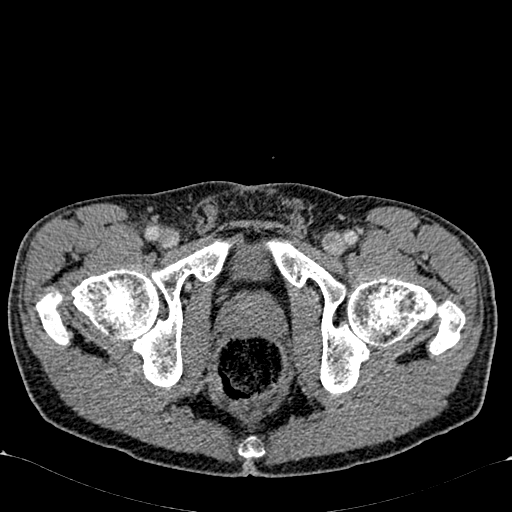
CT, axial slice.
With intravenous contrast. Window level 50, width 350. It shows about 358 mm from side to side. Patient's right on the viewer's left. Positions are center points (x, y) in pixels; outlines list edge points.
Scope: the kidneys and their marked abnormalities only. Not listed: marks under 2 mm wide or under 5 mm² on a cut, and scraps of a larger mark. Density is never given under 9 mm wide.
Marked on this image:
The slice lies below the level of the kidney, by roughly 18 cm; no kidney tissue is cut.